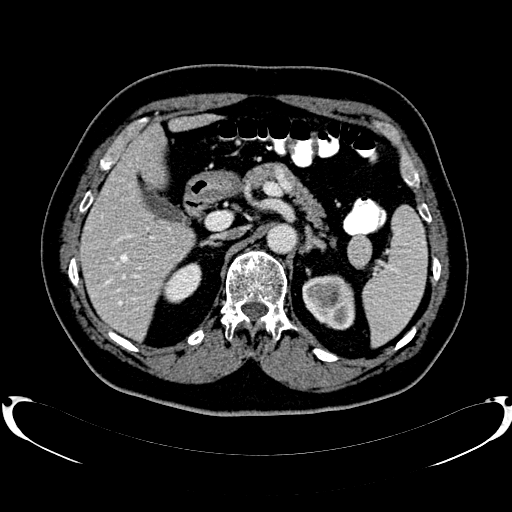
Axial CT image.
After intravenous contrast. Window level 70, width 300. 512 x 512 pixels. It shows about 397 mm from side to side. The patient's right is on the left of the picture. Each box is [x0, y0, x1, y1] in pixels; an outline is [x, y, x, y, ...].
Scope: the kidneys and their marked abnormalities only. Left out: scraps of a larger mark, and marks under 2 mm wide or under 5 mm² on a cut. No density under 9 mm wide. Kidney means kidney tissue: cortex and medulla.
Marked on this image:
Right kidney tissue: [163, 262, 203, 304], cut through its upper pole. Left kidney tissue: [300, 274, 357, 332]; the slice crosses its upper pole.
No abnormality is recorded in either kidney on this cut.